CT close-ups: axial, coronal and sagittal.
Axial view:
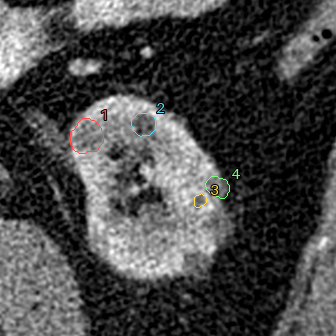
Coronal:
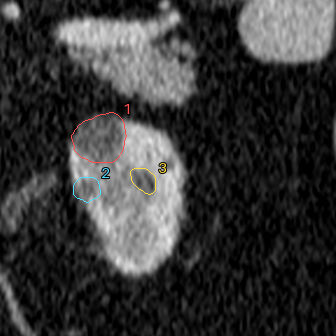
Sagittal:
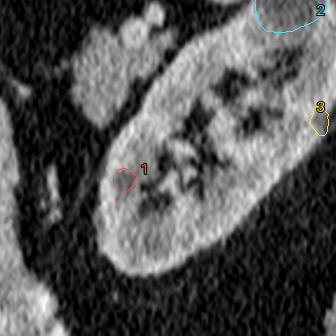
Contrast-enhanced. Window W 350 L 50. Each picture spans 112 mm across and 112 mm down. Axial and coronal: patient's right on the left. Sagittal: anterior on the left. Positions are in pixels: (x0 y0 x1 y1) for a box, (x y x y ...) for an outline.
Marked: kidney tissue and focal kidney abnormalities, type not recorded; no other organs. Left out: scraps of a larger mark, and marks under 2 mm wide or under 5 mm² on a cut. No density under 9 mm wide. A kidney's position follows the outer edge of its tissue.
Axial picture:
Left kidney tissue: outline (111 96 131 96 135 99 146 101 164 110 169 115 172 115 189 134 196 139 198 146 212 162 212 165 219 174 219 178 212 178 208 182 207 186 213 194 224 198 224 208 219 208 209 213 203 219 203 224 200 228 203 235 217 246 212 254 199 248 193 253 186 253 182 257 181 274 170 279 136 281 119 274 110 269 102 257 95 252 88 238 88 184 81 177 74 163 74 156 71 150 73 148 80 152 85 152 87 150 97 149 102 142 102 133 100 129 94 122 80 120 80 117 89 108 98 103 100 99 106 99).
1. Focal abnormality of the left kidney, anteromedial part, 11 by 10 mm, attenuation near 45 HU, darker than the nearby kidney tissue (about 95 HU).
2. Focal abnormality of the left kidney, anterior part, 8 by 7 mm.
3. Focal abnormality of the left kidney, under 5 mm on this cut.
4. The left kidney has a focal abnormality of 8 by 6 mm, lateral part.
Marked but not outlined on the picture:
12 by 10 mm focal abnormality of the left kidney, at (180 246 216 278); about 15 HU inside, lower than the kidney tissue beside it (about 110 HU).
Focal abnormality of the left kidney, at (198 206 235 248); only its edge is cut here.
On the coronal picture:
Left kidney tissue: outline (126 123 142 125 157 130 175 150 175 156 167 159 165 163 166 167 169 169 171 168 177 160 182 173 182 209 177 241 170 254 155 272 141 277 132 277 118 272 107 259 100 235 94 226 85 203 99 194 97 182 92 179 83 179 74 182 70 164 70 147 73 143 76 144 76 149 83 156 92 160 113 160 121 150 124 137 123 126).
1. Focal abnormality of the left kidney, medial part, 18 by 16 mm.
2. Focal abnormality of the left kidney, medial part, 8 by 8 mm.
3. 10 by 6 mm focal abnormality of the left kidney.
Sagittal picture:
Left kidney tissue: outline (245 0 257 0 260 21 266 29 275 31 291 30 308 23 321 14 325 6 325 0 334 0 335 2 335 104 329 113 317 110 312 122 318 130 318 138 311 151 249 214 241 227 236 229 230 237 226 238 220 245 208 247 199 255 192 256 186 264 180 265 169 273 161 274 156 278 129 277 117 270 101 252 98 243 99 188 111 151 124 127 140 110 141 104 148 96 150 87 162 77 178 55 205 32 214 30) (partly outside the picture).
1. 7 by 6 mm focal abnormality of the left kidney, anterior part.
2. Focal abnormality of the left kidney, partly outside the picture.
3. 9 by 6 mm focal abnormality of the left kidney, posterior part.
Marked but not outlined on the picture:
Left renal focal abnormality, at (142 241 172 259); seen only at its margin on this cut.
The focal abnormality at (131 113 156 137) (axial), (130 168 156 195) (coronal) and (113 168 137 194) (sagittal) is one and the same: left kidney, anterior lower pole, transverse 7 mm, AP 7 mm, craniocaudal 8 mm.